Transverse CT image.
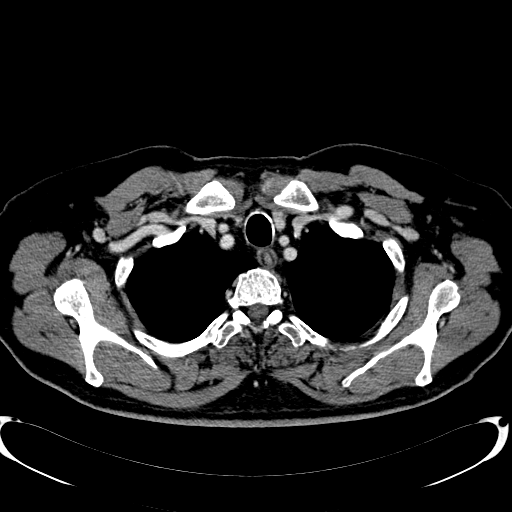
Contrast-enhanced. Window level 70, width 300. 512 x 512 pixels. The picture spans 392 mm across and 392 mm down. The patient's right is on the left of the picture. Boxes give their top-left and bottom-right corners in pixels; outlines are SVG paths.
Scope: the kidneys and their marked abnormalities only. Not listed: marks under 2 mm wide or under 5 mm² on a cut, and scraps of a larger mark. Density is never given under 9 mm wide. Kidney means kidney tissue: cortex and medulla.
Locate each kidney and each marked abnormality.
This slice is about 24 cm above the level of the kidneys and shows no kidney.